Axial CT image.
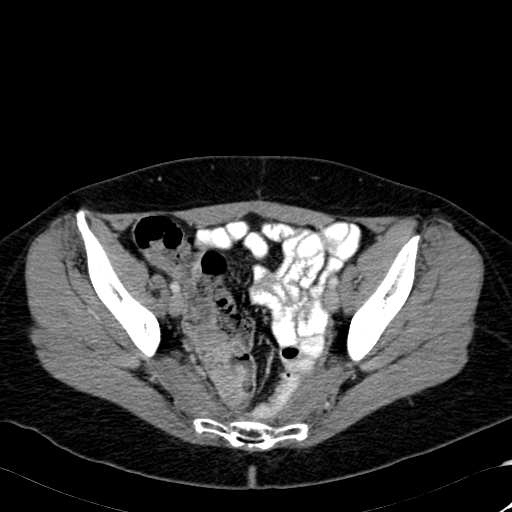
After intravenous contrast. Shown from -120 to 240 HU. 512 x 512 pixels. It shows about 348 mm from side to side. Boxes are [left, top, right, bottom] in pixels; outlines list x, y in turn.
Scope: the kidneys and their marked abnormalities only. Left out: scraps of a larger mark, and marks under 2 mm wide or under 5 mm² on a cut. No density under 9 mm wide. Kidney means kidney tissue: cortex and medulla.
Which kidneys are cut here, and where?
This slice is about 8 cm below the level of the kidneys and shows no kidney.
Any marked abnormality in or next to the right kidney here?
No.
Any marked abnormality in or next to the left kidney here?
No.